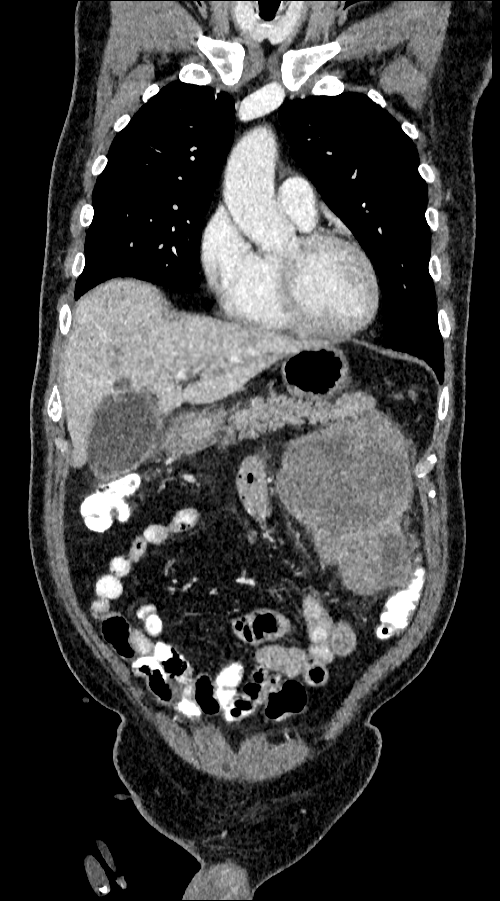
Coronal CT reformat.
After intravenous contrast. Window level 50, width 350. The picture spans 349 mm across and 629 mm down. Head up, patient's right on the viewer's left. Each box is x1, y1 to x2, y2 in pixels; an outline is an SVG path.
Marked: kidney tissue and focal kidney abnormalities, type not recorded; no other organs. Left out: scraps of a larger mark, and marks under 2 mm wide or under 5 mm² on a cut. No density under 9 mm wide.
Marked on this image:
No right kidney on this image. No left kidney tissue is outlined on this cut, only the abnormality.
Abnormality of the left kidney, 128 x 99 mm, outline M360 415L378 416L385 418L396 426L398 431L409 443L410 474L413 495V500L405 511L404 519L400 524L405 528L407 536L411 541V547L415 552L410 562L412 570L409 573L413 578L406 580L399 585L388 589H384L371 596H358L351 592L342 578L337 567L334 564L326 561L318 554L308 531L297 524V522L291 517L290 514L287 513L281 505L278 499L276 481L284 449L291 441L307 433L324 428L327 424H341Z; average density 55 HU.